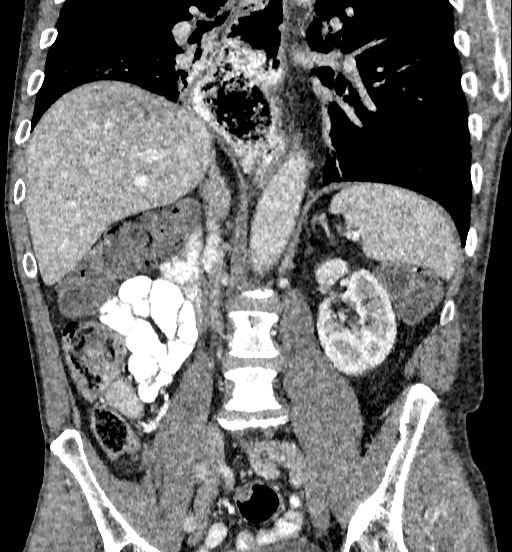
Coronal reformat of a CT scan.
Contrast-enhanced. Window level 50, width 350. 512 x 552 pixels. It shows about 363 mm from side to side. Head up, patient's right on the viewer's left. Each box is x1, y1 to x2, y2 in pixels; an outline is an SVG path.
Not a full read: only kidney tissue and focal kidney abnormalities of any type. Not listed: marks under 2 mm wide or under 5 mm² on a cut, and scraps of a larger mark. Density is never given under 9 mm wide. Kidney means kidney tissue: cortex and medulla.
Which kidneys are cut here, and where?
No right kidney on this image. Left kidney tissue: in two parts, outline M326 260H341L346 262L348 266V273L328 291L324 290L323 286L316 276L317 268Z and outline M361 270L371 273L384 289L387 296L390 299L395 316L396 339L391 351L380 366L359 375H348L341 372L334 365V363L330 360L323 349L322 342L318 335L317 318L320 312V308L322 306V302L327 298L329 300L334 315L343 323V325L347 328H349L353 325L358 319V317L351 307L350 303L346 299H343V294L347 290L348 284L353 276V272H359Z.
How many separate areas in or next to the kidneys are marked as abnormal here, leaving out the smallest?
None.
No focal abnormality is marked in the left kidney on this image.